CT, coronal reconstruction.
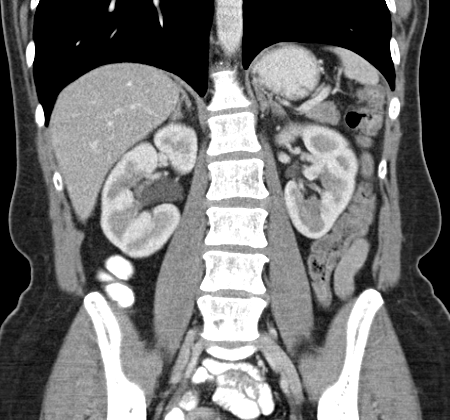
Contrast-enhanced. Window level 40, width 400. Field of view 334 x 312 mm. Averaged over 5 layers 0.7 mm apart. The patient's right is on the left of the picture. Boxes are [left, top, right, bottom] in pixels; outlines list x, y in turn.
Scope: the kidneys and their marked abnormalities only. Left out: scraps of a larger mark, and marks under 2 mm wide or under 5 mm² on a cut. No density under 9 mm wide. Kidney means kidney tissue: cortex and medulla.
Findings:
The right renal parenchyma is at [99, 123, 199, 260]. The left renal parenchyma is at [277, 124, 359, 241].
No focal lesion is recorded in either kidney on this cut.